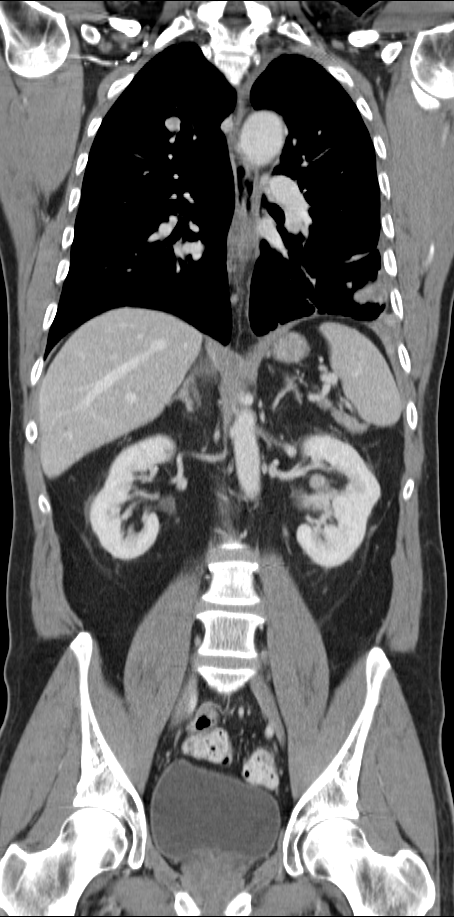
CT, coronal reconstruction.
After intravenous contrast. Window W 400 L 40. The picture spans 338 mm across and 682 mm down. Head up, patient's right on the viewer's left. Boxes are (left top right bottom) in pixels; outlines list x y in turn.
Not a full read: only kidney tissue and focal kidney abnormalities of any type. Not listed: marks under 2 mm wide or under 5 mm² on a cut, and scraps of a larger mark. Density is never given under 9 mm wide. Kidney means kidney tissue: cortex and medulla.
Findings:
The right renal parenchyma is at (89 435 175 562). Left kidney tissue: outline (320 435 330 436 342 441 357 452 375 476 381 491 381 496 378 499 366 523 363 541 359 548 343 563 331 568 326 568 319 565 307 555 299 542 297 531 301 524 308 523 311 526 323 528 327 524 335 524 337 522 334 507 331 503 332 498 326 490 341 489 341 486 345 482 345 477 325 460 318 460 308 457 305 455 303 449 305 442 308 439).
The left kidney has a focal lesion of 28 by 20 mm, medial part, at (304 472 332 511); attenuation near 110 HU, hypodense to the adjacent parenchyma (140 HU).
The right kidney shows no marked focal lesion here.